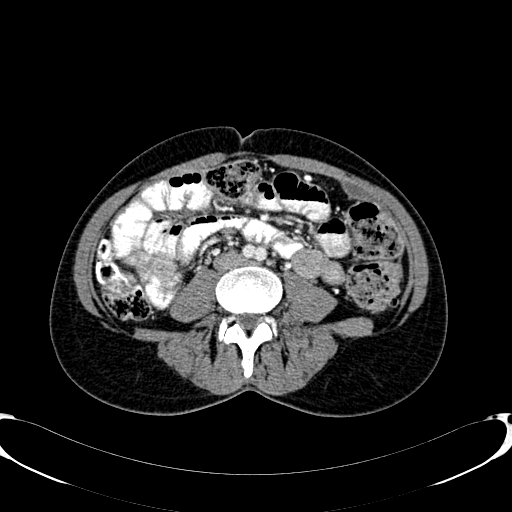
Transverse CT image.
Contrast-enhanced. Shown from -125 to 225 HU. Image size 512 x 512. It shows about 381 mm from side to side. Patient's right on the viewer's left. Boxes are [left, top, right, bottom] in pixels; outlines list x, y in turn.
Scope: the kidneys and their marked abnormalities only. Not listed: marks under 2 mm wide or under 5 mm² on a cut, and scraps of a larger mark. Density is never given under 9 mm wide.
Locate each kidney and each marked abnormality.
The slice lies below the level of the kidneys, by less than 3 cm; no kidney tissue is cut.